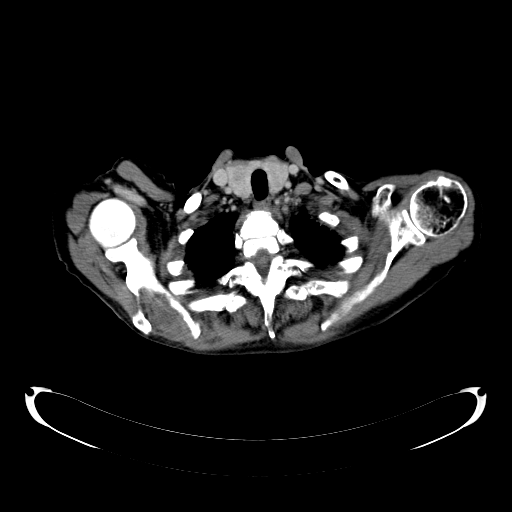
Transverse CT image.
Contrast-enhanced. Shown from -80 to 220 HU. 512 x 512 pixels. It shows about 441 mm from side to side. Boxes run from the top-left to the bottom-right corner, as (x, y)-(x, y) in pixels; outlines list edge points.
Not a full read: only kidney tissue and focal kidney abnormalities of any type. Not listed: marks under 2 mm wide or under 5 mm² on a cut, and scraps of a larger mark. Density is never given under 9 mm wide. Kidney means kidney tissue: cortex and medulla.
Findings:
No kidney is on this slice, which lies roughly 21 cm above the level of the kidneys.